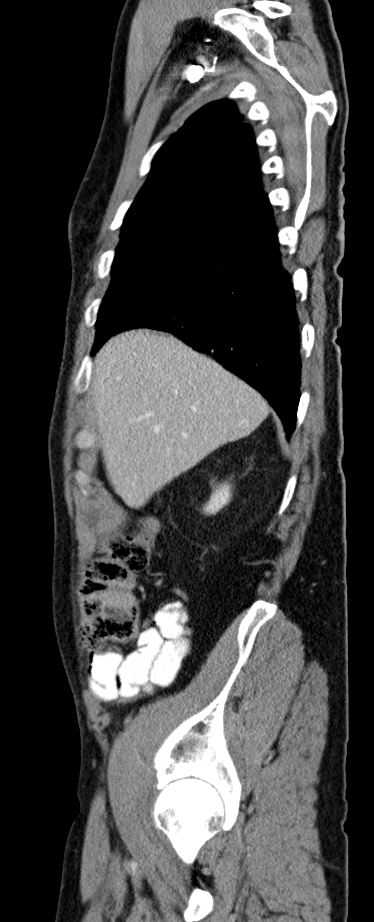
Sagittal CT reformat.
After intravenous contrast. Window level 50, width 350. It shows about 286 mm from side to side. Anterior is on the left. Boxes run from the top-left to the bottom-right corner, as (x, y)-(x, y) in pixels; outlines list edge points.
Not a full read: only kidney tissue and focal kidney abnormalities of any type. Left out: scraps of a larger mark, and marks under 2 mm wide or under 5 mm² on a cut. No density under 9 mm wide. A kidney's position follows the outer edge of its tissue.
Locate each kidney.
Right kidney tissue: outline (222, 483) (227, 483) (230, 485) (230, 499) (229, 501) (225, 506) (216, 513) (205, 513) (204, 512) (204, 506) (206, 502) (213, 493) (214, 490).
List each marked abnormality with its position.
The right kidney shows no marked focal abnormality here.